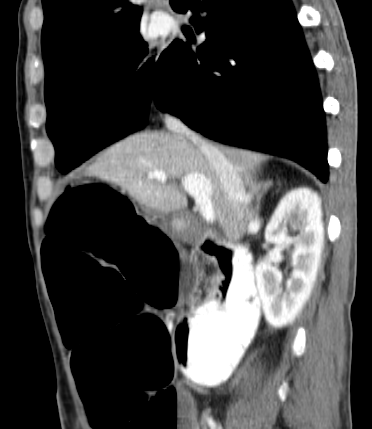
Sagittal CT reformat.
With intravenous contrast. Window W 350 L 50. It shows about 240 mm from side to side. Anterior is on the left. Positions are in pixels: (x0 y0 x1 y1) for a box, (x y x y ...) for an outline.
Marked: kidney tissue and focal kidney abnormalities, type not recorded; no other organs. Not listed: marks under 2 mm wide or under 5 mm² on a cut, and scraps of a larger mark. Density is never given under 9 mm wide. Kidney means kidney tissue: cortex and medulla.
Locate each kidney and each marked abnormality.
The right renal parenchyma is at (254 184 325 329).
No focal lesion is recorded in the right kidney on this cut.